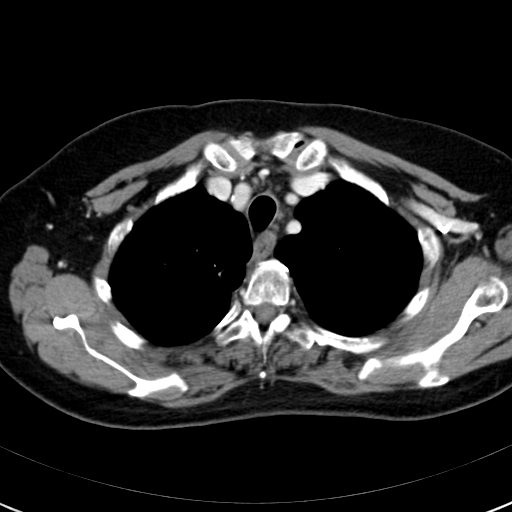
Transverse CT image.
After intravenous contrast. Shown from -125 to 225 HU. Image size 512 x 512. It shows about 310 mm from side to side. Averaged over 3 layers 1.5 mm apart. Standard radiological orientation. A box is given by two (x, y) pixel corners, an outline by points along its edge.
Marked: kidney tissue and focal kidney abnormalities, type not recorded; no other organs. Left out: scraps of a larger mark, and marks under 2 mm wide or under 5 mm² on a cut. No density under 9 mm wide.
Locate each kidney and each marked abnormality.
The slice lies above the level of the kidneys, by about 21 cm; no kidney tissue is cut.